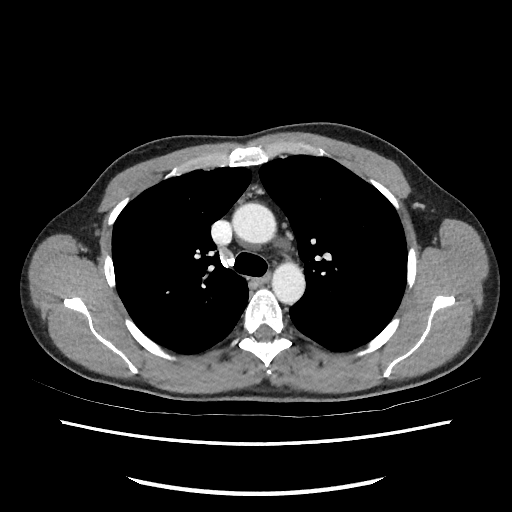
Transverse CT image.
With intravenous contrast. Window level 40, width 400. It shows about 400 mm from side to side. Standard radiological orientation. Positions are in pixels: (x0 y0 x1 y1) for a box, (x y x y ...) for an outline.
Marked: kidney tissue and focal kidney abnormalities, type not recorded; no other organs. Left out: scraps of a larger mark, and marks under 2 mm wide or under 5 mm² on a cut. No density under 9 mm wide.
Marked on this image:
This slice is roughly 20 cm above the level of the kidneys and shows no kidney.